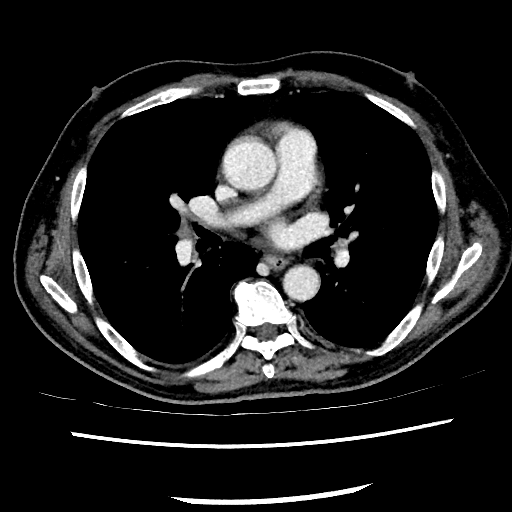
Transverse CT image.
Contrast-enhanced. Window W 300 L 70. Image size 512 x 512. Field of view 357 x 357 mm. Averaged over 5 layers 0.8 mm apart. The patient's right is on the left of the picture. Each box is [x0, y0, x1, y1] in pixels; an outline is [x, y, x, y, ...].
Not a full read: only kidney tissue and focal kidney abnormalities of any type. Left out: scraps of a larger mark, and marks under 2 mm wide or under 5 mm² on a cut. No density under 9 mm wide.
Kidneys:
The slice lies above the level of the kidneys, by about 13 cm; no kidney tissue is cut.